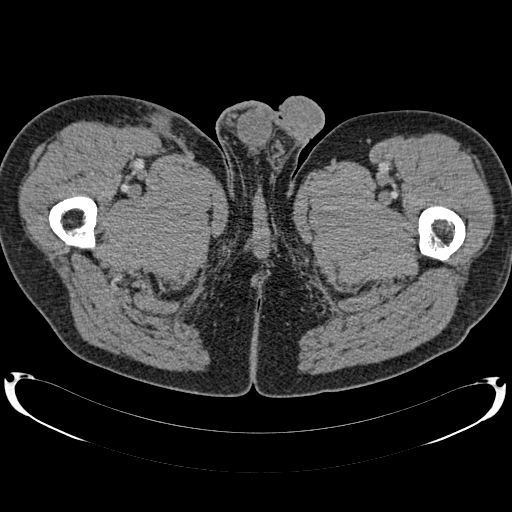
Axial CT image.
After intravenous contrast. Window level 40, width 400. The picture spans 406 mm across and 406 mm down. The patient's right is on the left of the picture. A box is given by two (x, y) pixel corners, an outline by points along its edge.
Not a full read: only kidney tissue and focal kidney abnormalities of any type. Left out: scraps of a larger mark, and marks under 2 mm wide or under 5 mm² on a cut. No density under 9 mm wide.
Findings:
This slice is about 27 cm below the level of the kidneys and shows no kidney.